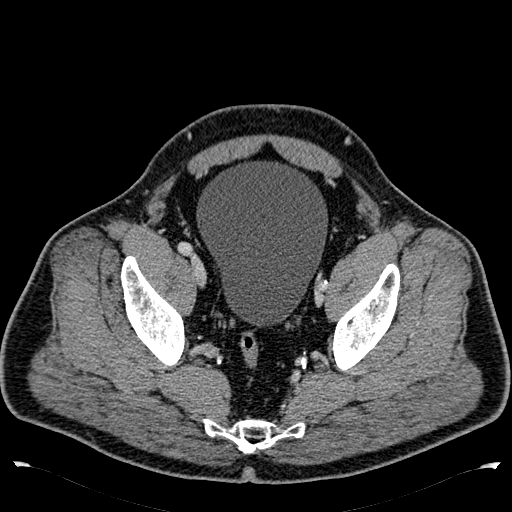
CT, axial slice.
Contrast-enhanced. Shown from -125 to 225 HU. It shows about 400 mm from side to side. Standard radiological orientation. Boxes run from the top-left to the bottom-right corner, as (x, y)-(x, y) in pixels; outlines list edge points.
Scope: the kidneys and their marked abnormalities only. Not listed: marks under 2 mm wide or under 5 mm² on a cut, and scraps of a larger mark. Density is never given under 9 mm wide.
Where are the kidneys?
This slice is roughly 14 cm below the level of the kidneys and shows no kidney.
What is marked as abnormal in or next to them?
None.